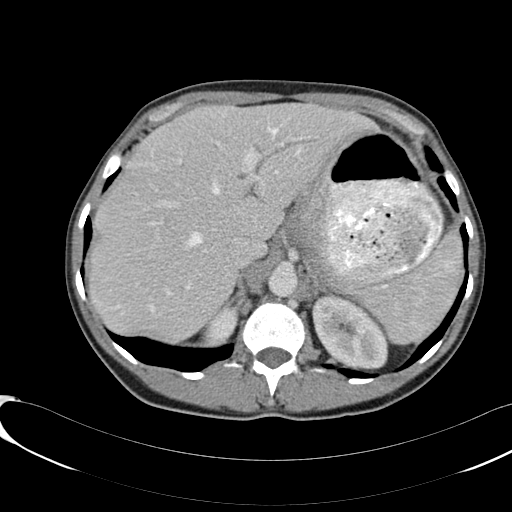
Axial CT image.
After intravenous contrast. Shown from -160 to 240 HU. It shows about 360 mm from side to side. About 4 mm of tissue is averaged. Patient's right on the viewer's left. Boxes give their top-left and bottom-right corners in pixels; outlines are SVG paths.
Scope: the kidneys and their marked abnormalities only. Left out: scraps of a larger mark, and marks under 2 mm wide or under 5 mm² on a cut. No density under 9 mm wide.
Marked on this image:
The right renal parenchyma is at x1=203 y1=307 x2=238 y2=348, cut through its upper pole. Left kidney tissue: x1=311 y1=295 x2=389 y2=370, at the level of its upper pole.
No lesion is recorded in either kidney on this cut.